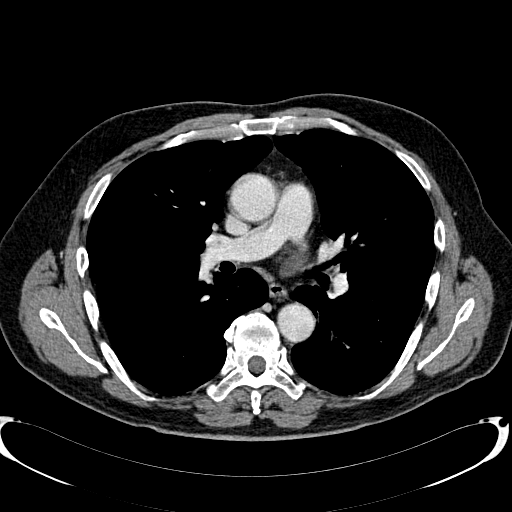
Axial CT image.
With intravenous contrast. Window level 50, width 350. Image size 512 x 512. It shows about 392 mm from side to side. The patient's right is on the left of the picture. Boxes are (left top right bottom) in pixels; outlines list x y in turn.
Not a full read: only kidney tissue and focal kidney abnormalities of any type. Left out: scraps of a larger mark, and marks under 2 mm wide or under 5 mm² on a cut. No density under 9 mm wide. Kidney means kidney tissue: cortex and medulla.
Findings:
No kidney is on this slice, which lies about 15 cm above the level of the kidneys.